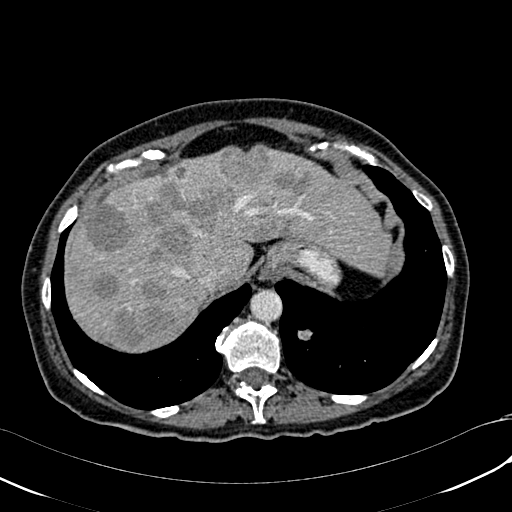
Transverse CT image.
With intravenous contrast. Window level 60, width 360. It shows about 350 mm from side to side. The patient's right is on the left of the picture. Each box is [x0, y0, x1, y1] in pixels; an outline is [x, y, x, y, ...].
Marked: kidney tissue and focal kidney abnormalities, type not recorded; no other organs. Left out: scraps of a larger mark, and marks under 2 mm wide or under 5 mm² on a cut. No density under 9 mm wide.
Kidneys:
The slice lies above the level of the kidneys, by about 4 cm; no kidney tissue is cut.